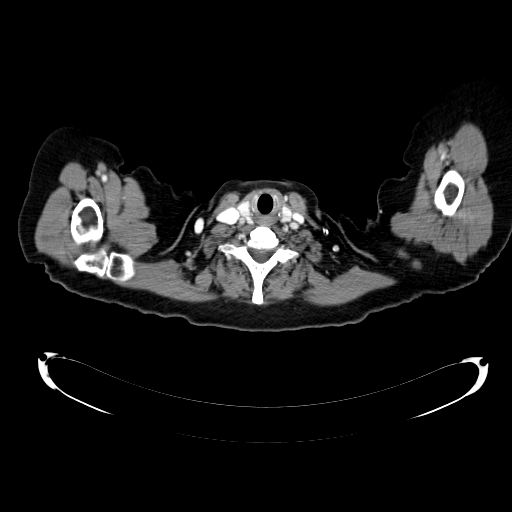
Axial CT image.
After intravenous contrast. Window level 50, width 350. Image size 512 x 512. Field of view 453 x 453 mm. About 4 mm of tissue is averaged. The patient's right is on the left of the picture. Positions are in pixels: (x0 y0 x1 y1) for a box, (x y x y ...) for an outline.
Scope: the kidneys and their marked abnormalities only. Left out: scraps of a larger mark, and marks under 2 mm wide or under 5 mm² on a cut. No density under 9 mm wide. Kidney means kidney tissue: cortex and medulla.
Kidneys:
This slice is roughly 29 cm above the level of the kidneys and shows no kidney.